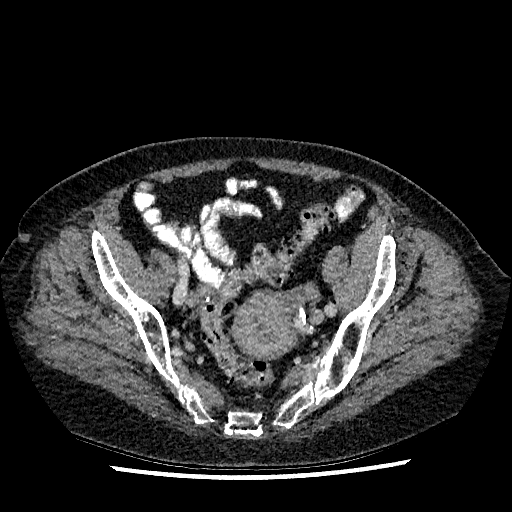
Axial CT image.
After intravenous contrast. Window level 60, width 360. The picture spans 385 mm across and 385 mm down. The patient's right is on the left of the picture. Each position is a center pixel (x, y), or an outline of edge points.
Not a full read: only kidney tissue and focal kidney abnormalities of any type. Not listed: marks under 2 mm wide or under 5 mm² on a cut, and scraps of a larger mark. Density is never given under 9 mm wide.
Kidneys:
The slice lies below the level of the kidneys, by about 11 cm; no kidney tissue is cut.